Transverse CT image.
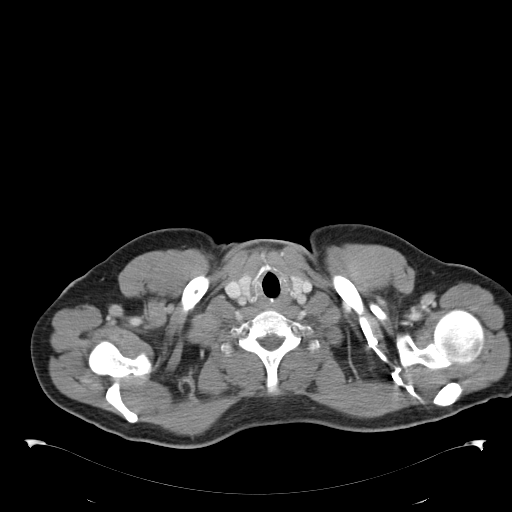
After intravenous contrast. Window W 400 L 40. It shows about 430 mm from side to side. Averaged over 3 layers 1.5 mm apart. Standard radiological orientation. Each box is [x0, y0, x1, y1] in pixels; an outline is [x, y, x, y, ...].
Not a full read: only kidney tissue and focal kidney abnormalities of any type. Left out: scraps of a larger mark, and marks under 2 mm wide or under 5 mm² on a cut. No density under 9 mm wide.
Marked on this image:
No kidney is on this slice, which lies about 28 cm above the level of the kidneys.